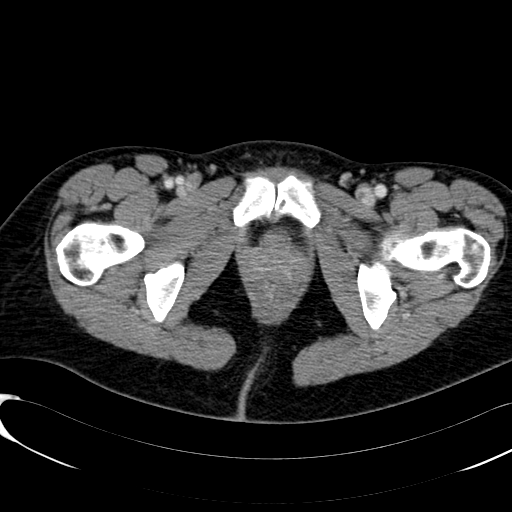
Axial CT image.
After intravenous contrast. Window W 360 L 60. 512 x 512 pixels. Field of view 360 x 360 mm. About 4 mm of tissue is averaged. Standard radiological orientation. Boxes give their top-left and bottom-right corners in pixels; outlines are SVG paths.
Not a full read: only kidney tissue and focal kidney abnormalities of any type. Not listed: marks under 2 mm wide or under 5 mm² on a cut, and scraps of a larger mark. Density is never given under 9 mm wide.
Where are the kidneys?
The slice lies below the level of the kidneys, by roughly 18 cm; no kidney tissue is cut.
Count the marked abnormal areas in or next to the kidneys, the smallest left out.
None.